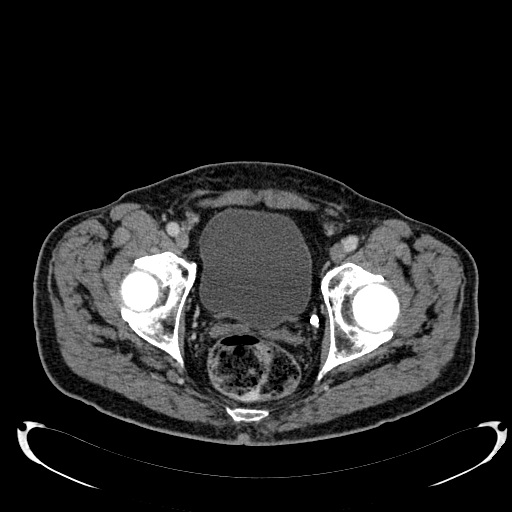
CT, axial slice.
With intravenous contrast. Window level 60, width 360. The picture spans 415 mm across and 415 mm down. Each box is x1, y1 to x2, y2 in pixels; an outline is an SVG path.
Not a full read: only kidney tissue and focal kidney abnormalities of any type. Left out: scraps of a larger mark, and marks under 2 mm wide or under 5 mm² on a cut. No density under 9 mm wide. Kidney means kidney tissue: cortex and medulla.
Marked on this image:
This slice is roughly 15 cm below the level of the kidneys and shows no kidney.